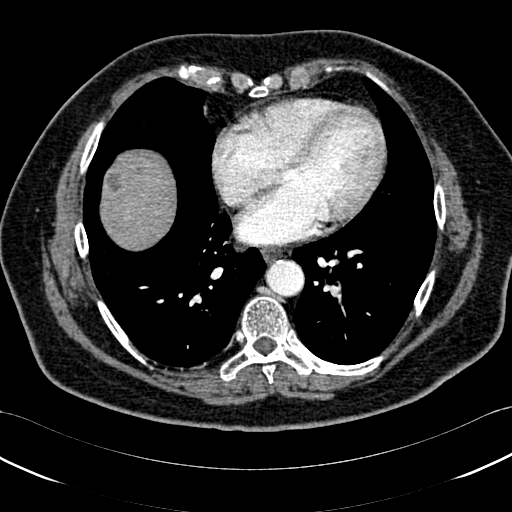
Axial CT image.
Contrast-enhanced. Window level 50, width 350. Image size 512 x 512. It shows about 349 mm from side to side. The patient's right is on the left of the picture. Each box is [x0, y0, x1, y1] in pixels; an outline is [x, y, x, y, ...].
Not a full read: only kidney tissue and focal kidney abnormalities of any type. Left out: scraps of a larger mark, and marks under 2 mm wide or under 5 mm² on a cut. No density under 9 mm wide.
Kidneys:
No kidney is on this slice, which lies roughly 7 cm above the level of the kidneys.